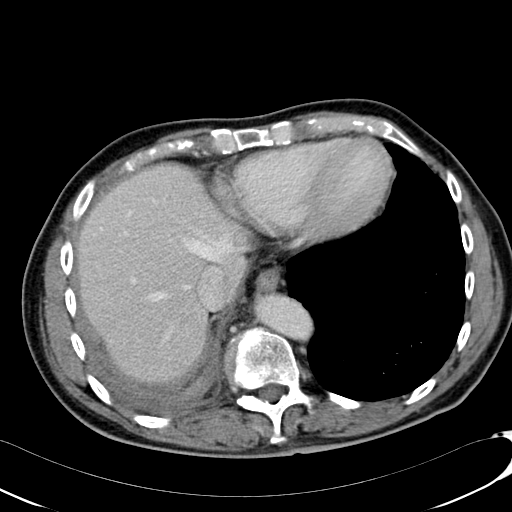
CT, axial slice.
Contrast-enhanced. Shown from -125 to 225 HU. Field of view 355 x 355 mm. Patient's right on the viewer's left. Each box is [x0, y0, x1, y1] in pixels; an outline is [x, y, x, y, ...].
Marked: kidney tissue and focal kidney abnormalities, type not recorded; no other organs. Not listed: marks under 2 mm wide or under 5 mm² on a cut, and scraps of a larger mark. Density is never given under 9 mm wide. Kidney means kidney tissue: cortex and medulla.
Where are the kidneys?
The slice lies above the level of the kidneys, by roughly 4 cm; no kidney tissue is cut.
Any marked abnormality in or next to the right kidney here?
No.
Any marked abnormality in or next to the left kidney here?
No.